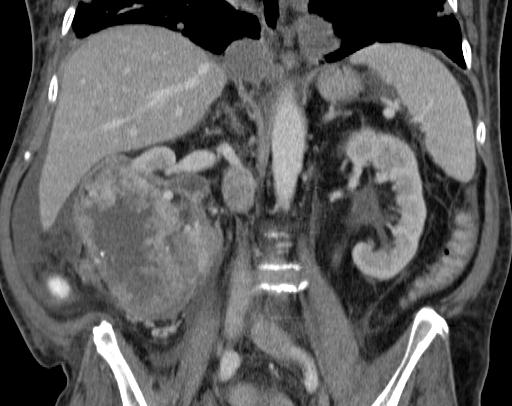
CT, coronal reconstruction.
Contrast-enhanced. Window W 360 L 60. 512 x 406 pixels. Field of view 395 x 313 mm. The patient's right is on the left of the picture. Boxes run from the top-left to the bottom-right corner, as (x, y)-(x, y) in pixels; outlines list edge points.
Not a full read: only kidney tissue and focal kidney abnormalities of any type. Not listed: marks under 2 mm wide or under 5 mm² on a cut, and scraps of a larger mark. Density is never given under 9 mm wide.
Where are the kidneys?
Right kidney tissue: in two parts, outline (155, 146) (170, 147) (175, 154) (176, 161) (175, 165) (165, 171) (156, 171) (152, 175) (149, 175) (148, 174) (149, 172) (145, 169) (139, 169) (137, 167) (133, 166) (134, 159) (136, 159) (144, 152) and (177, 208)-(212, 222). The left renal parenchyma is at (342, 127)-(428, 284).
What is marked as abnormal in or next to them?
Abnormality of the right kidney, 136 x 117 mm, outline (109, 154) (123, 154) (133, 158) (133, 164) (135, 167) (138, 167) (140, 169) (146, 169) (149, 172) (150, 177) (147, 177) (146, 178) (150, 184) (164, 189) (171, 189) (173, 191) (174, 198) (171, 203) (177, 206) (182, 206) (179, 211) (184, 218) (206, 218) (219, 229) (222, 230) (224, 235) (223, 240) (220, 243) (222, 249) (218, 252) (220, 253) (218, 263) (220, 266) (214, 269) (206, 275) (208, 276) (206, 282) (212, 286) (204, 295) (189, 303) (184, 311) (180, 313) (175, 319) (163, 319) (161, 321) (152, 321) (150, 323) (136, 321) (134, 320) (132, 315) (127, 315) (121, 309) (115, 307) (117, 303) (111, 300) (111, 297) (106, 291) (106, 288) (97, 288) (93, 282) (90, 282) (80, 276) (76, 276) (78, 272) (76, 270) (76, 265) (79, 264) (85, 258) (85, 252) (84, 247) (80, 243) (82, 237) (80, 235) (77, 235) (79, 231) (72, 224) (74, 219) (72, 217) (72, 212) (74, 211) (72, 206) (75, 203) (73, 199) (78, 195) (80, 191) (79, 187) (83, 183) (82, 181) (87, 175) (92, 172) (92, 169) (95, 165) (102, 158); average density 50 HU.
No abnormality is recorded in the left kidney on this cut.